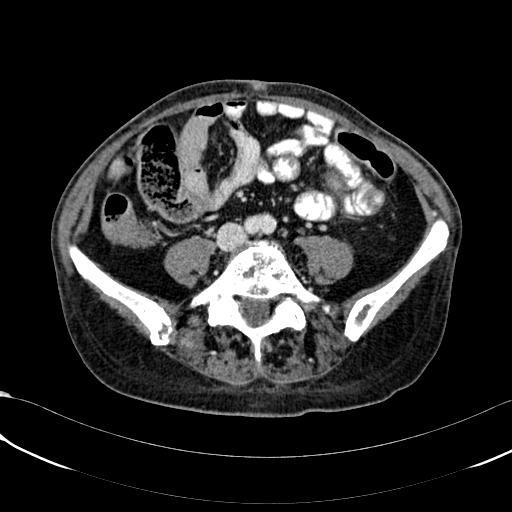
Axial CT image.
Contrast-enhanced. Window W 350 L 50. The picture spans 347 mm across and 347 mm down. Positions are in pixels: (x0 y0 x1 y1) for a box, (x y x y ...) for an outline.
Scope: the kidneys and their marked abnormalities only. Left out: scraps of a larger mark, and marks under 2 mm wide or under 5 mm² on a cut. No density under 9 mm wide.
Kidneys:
The slice lies below the level of the kidneys, by less than 3 cm; no kidney tissue is cut.